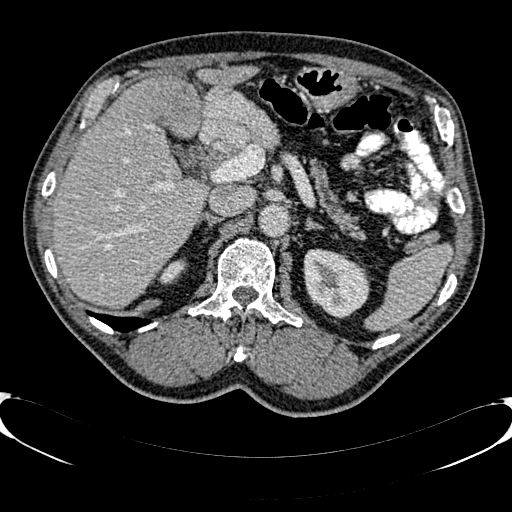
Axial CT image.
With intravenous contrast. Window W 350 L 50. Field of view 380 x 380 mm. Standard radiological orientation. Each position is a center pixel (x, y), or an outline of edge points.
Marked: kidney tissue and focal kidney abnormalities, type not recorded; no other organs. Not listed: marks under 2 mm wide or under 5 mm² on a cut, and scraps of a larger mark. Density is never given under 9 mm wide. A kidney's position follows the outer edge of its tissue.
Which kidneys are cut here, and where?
Right kidney tissue: outline (178, 259) (181, 259) (185, 262) (186, 264) (185, 270) (180, 274) (179, 277) (176, 280) (172, 282) (163, 281) (161, 279) (171, 261), cut through its upper pole. Left kidney tissue: outline (314, 249) (320, 249) (326, 252) (342, 255) (356, 263) (363, 269) (365, 273) (365, 278) (368, 282) (368, 292) (364, 303) (357, 310) (353, 311) (349, 315) (341, 318) (333, 317) (326, 312) (321, 305) (314, 302) (307, 291) (304, 274) (304, 258) (306, 256) (306, 253) (308, 254); the slice crosses its upper pole.
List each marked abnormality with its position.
No focal abnormality is recorded in either kidney on this cut.